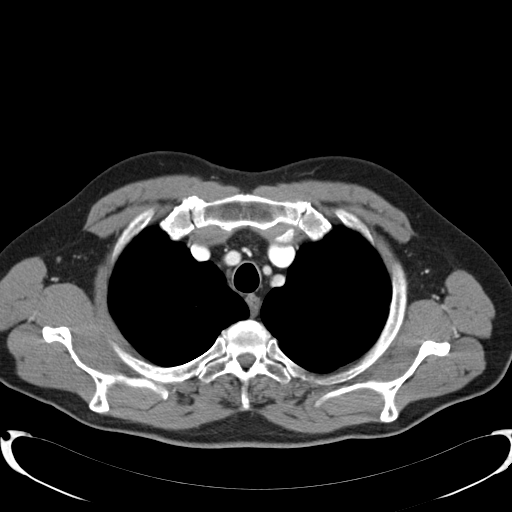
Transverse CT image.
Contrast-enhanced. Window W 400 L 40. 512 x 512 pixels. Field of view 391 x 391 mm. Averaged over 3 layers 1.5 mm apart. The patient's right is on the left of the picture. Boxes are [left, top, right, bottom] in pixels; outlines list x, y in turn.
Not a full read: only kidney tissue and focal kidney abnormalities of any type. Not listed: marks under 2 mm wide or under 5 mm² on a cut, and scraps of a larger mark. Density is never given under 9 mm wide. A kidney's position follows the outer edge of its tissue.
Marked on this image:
The slice lies above the level of the kidney, by roughly 27 cm; no kidney tissue is cut.